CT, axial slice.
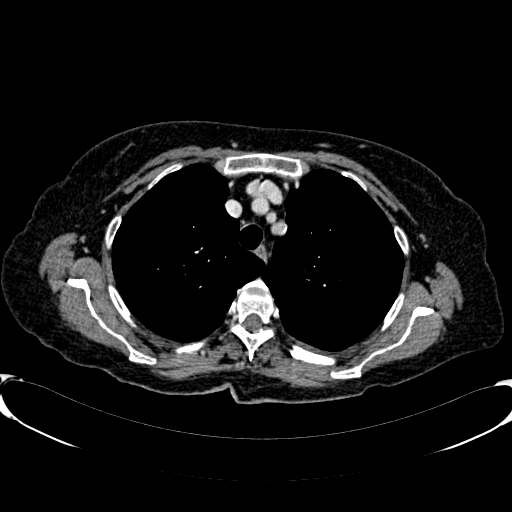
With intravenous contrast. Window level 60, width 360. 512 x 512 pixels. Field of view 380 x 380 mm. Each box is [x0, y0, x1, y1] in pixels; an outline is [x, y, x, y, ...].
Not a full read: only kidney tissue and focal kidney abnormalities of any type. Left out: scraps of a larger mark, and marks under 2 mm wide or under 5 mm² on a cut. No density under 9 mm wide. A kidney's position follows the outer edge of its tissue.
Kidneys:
The slice lies above the level of the kidney, by roughly 24 cm; no kidney tissue is cut.